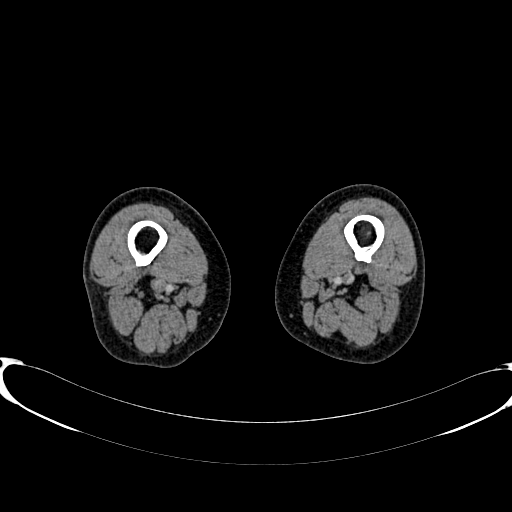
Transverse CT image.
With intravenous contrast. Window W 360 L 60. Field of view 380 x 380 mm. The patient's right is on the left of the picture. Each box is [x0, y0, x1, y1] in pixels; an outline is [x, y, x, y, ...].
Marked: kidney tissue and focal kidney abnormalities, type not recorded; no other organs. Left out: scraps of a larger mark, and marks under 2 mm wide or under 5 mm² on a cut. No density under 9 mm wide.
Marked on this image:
This slice is about 43 cm below the level of the kidneys and shows no kidney.